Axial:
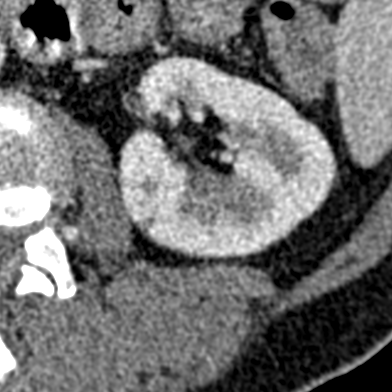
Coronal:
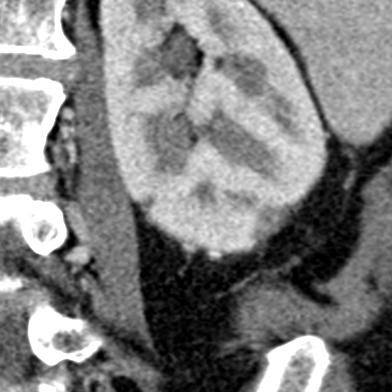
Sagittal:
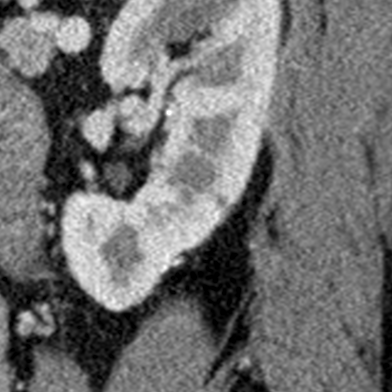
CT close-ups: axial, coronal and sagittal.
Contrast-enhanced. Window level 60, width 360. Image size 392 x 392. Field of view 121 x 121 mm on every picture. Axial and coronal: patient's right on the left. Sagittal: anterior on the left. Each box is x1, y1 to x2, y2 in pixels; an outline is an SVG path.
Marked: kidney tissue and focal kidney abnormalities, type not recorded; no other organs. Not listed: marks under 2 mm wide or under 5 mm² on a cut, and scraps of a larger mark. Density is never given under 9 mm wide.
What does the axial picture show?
Left kidney x1=117 y1=54 x2=341 y2=261.
5 mm abnormality of the left kidney, posteromedial part, at x1=139 y1=216 x2=159 y2=232.
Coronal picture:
Left kidney tissue: outline M101 0H247L261 14L272 28L277 39L290 53L297 70L302 76L307 92L313 100L315 112L322 122L325 134L324 169L311 190L291 211L283 212L275 208H261L256 211L260 215L259 226L265 231L250 249L223 256L193 250L155 224L144 212L140 204L132 198L121 177L118 158L111 139L107 101L106 46L103 41L101 26Z (partly outside the picture).
Left renal abnormality, at x1=140 y1=193 x2=159 y2=207; smaller than 5 mm in this plane.
The left kidney has an abnormality of 10 mm, lateral lower pole, at x1=253 y1=206 x2=289 y2=231.
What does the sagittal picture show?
Left kidney x1=58 y1=0 x2=284 y2=316 (partly outside the picture).
- The left kidney has an abnormality of 16 mm, lower pole, at x1=99 y1=223 x2=146 y2=279.
- Left renal abnormality, at x1=215 y1=193 x2=230 y2=206; smaller than 5 mm in this plane.
The abnormality at x1=139 y1=216 x2=159 y2=232 (axial), x1=140 y1=193 x2=159 y2=207 (coronal) and x1=215 y1=193 x2=230 y2=206 (sagittal) is one and the same: left kidney, posteromedial part, at the junction of the lower pole and mid portion, 5 mm wide, 4 mm deep and 3 mm tall on these cuts.